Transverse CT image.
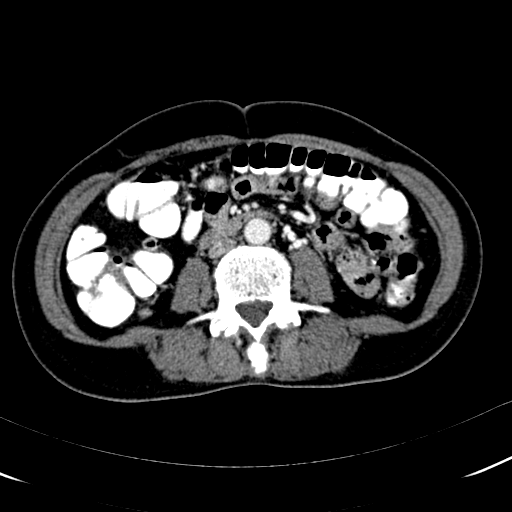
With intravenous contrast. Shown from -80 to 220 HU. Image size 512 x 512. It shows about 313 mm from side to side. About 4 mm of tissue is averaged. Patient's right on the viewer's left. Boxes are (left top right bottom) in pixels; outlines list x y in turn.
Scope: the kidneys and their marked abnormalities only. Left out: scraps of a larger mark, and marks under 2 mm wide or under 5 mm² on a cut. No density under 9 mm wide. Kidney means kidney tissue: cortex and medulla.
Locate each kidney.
This slice is less than 3 cm below the level of the kidneys and shows no kidney.
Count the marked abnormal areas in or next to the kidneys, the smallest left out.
None.